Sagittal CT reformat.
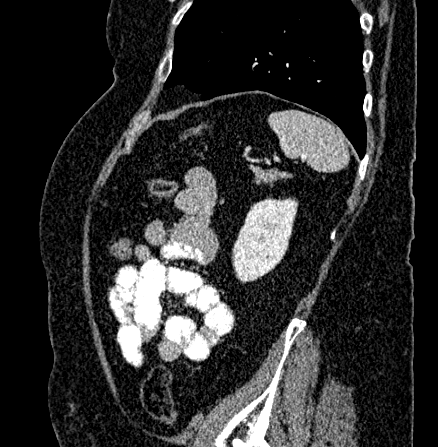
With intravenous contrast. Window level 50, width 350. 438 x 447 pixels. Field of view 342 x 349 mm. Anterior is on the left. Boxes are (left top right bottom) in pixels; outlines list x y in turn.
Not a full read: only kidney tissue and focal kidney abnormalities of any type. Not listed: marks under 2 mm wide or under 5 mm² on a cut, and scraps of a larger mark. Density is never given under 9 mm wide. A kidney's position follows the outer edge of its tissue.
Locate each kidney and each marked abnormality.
Left kidney (231 197 299 284).